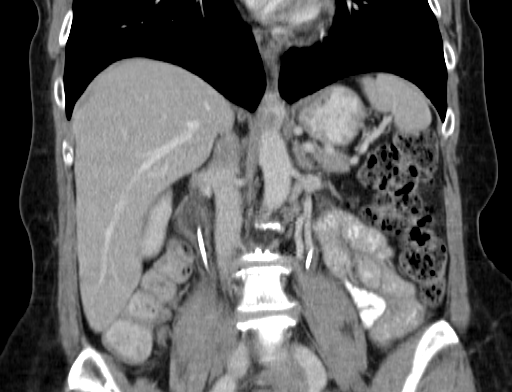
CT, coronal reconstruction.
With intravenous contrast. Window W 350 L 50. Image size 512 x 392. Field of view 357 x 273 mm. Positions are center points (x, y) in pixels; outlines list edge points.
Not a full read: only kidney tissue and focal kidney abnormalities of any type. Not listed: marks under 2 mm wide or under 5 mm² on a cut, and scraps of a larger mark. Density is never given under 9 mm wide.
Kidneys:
Right kidney tissue: outline (166, 192) (171, 192) (172, 212) (167, 224) (165, 238) (159, 252) (149, 258) (144, 256) (141, 251) (141, 237) (143, 227) (146, 223) (151, 207). The left kidney is not seen on this cut.
No focal abnormality is marked in the right kidney on this image.